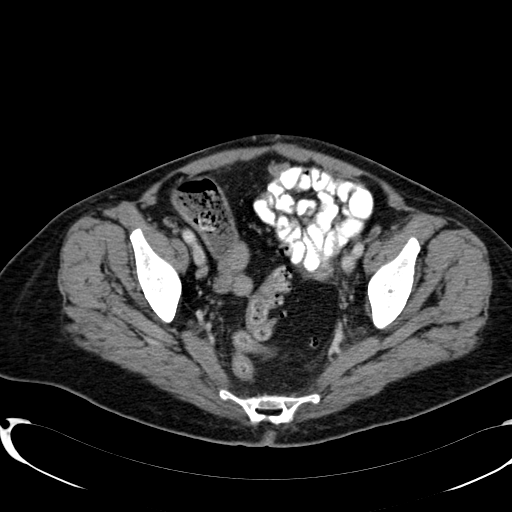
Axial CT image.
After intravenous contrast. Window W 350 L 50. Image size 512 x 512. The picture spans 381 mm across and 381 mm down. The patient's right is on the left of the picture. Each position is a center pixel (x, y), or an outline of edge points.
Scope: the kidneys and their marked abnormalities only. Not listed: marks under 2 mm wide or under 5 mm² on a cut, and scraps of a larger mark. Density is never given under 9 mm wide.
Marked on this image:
This slice is about 11 cm below the level of the kidneys and shows no kidney.